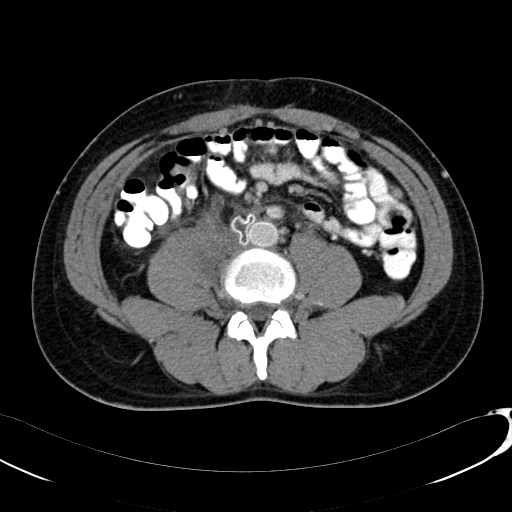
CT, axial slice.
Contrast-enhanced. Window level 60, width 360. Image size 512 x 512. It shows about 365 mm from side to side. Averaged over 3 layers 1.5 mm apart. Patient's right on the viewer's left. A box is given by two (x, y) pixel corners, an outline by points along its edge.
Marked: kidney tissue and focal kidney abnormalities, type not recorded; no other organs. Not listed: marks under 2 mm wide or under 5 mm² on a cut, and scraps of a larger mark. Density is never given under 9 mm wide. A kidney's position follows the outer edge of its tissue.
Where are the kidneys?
The slice lies below the level of the kidneys, by less than 3 cm; no kidney tissue is cut.
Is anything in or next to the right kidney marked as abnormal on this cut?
No.
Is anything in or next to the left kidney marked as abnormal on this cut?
No.